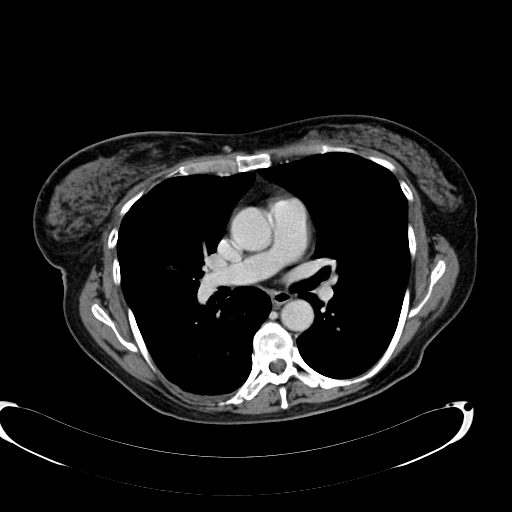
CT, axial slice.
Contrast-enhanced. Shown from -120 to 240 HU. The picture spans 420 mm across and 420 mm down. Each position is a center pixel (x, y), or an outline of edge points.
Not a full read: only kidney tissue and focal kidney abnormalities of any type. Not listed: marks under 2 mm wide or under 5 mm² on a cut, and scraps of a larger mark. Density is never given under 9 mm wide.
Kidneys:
This slice is roughly 13 cm above the level of the kidneys and shows no kidney.